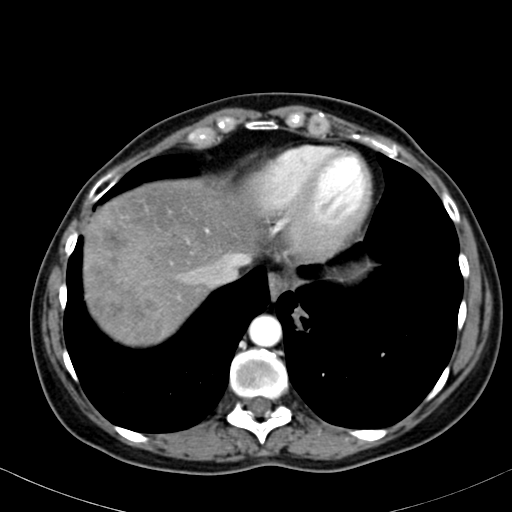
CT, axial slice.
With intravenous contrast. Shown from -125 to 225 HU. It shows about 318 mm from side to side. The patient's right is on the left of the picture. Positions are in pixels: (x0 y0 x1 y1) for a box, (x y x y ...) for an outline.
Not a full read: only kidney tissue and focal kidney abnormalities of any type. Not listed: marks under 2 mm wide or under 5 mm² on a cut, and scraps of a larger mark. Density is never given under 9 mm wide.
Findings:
The slice lies above the level of the kidneys, by about 5 cm; no kidney tissue is cut.